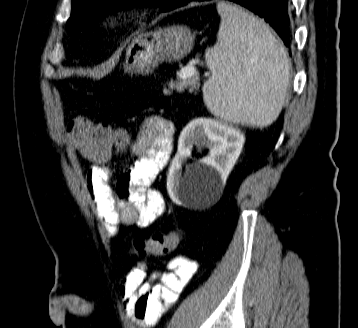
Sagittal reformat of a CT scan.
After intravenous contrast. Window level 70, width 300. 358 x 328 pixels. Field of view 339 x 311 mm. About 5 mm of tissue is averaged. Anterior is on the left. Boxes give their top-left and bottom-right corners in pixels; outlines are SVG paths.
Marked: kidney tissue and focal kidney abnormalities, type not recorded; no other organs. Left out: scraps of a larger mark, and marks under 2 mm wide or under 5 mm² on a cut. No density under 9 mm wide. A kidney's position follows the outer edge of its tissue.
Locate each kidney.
Left kidney tissue: outline M197 117L210 118L221 127H232L239 129L244 135V145L241 155L233 167L224 184L222 176L218 171L205 163L198 162L199 159L203 158L209 153V150L206 147L194 146L190 156L182 166V170L184 172L176 191L178 198L182 204L181 205L172 201L168 192L167 178L170 165L177 152L178 138L187 124Z.
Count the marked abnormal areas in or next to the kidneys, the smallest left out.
One.
Focal abnormality of the left kidney, lower pole, 47 by 45 mm, outline M192 162L206 163L222 174L223 191L219 201L212 207L204 211H194L184 207L179 201L176 192L179 180L185 171L186 167Z; average density 10 HU, near water density.